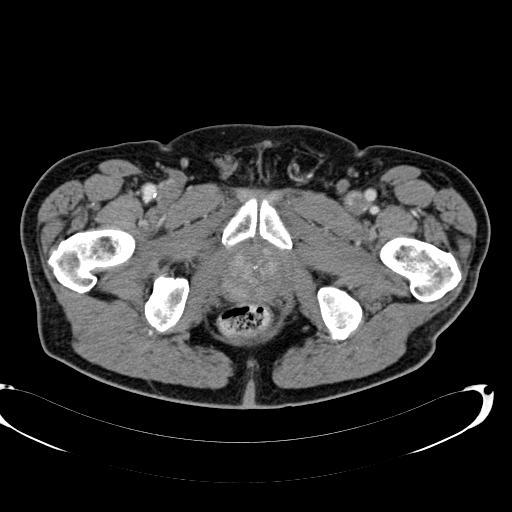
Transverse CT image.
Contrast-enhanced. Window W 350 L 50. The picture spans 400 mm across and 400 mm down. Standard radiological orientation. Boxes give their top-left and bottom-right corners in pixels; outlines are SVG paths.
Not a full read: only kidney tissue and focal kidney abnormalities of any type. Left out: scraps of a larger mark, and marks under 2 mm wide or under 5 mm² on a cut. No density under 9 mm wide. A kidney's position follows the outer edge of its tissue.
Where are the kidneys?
The slice lies below the level of the kidney, by roughly 20 cm; no kidney tissue is cut.
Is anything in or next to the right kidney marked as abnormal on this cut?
No.
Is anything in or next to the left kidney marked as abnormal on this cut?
No.